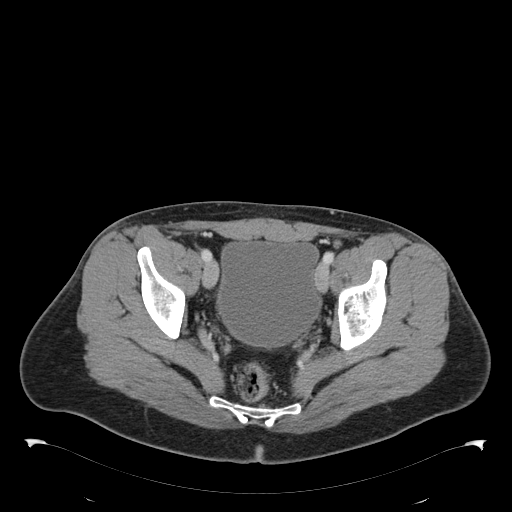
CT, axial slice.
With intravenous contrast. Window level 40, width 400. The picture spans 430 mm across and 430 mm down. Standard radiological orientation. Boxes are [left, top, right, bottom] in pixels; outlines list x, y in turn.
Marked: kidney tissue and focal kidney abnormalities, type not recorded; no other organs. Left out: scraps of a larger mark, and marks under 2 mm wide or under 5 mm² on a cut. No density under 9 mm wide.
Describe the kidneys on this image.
The slice lies below the level of the kidneys, by about 17 cm; no kidney tissue is cut.